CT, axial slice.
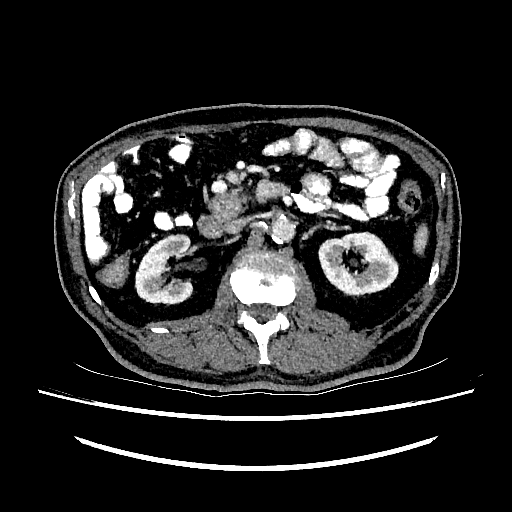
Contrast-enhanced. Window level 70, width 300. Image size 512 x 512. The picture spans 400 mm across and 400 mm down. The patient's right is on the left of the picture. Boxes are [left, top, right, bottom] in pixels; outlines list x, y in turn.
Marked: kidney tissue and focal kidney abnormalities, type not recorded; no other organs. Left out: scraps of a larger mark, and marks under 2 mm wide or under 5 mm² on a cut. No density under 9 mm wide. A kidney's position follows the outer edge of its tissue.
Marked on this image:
Right kidney [133, 232, 195, 306]; the slice crosses its middle third. Left kidney [317, 230, 401, 298].
No focal abnormality is marked in either kidney on this image.